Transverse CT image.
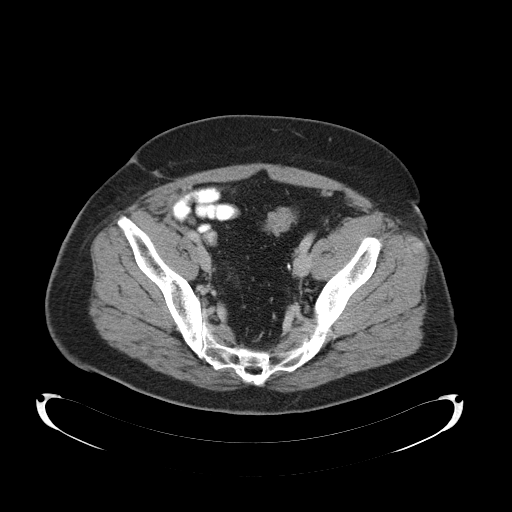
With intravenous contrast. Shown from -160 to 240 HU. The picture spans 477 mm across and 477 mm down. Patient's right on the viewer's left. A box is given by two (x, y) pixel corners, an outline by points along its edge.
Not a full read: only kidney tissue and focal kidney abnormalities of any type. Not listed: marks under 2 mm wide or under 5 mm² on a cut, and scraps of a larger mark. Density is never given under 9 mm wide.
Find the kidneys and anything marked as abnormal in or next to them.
No kidney is on this slice, which lies roughly 14 cm below the level of the kidneys.